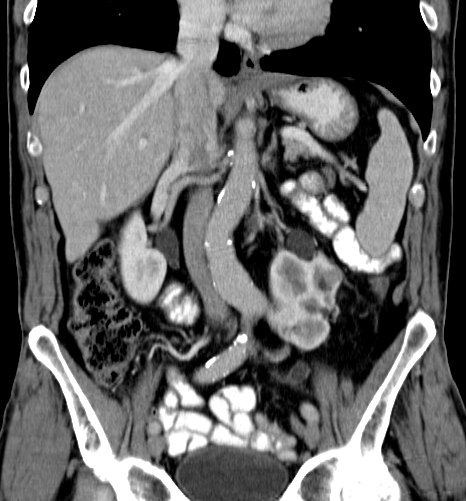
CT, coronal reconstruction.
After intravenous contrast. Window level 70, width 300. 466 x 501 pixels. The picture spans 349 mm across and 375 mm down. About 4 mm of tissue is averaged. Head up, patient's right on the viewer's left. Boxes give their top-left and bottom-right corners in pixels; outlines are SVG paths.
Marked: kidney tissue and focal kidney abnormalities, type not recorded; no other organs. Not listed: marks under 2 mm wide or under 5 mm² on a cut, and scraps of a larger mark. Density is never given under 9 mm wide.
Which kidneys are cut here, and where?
Right kidney tissue: x1=117 y1=210 x2=168 y2=306. Left kidney x1=266 y1=247 x2=345 y2=353.
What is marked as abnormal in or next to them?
Lesion of the left kidney, lateral part, 7 by 6 mm, at x1=320 y1=307 x2=331 y2=318.
No focal abnormality is marked in the right kidney on this image.